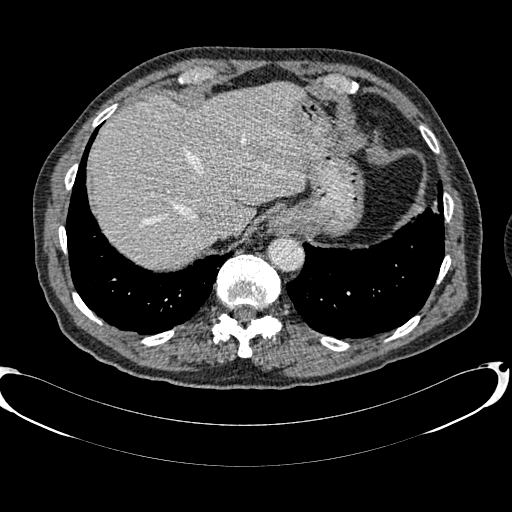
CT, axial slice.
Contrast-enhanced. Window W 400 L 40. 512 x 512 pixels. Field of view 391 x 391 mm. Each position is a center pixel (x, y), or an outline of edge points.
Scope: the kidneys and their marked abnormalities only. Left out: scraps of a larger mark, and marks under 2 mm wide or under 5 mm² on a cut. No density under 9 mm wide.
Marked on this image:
The slice lies above the level of the kidneys, by roughly 4 cm; no kidney tissue is cut.